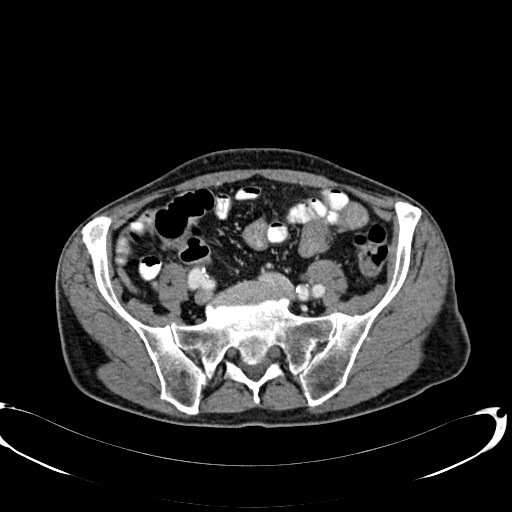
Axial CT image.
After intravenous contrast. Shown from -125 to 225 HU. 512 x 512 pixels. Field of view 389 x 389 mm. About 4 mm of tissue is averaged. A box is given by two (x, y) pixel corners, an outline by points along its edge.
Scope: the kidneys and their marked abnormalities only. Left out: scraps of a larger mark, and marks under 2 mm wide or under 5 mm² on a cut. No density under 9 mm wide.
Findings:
The slice lies below the level of the kidney, by about 8 cm; no kidney tissue is cut.